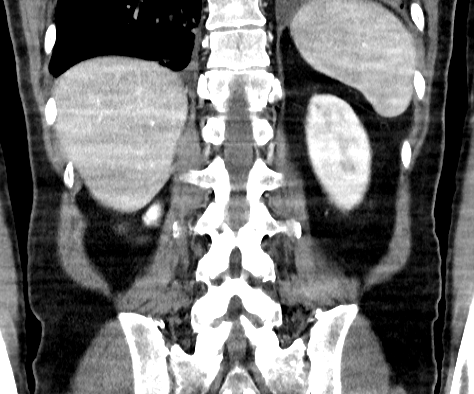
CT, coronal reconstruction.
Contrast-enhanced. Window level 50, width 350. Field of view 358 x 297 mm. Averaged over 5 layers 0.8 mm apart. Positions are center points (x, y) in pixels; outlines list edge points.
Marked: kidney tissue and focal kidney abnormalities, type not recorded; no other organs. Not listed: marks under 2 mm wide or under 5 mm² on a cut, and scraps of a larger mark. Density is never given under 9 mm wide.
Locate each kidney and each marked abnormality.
No right kidney on this image. Left kidney tissue: outline (320, 94) (333, 95) (343, 100) (349, 105) (365, 132) (369, 146) (370, 163) (368, 182) (362, 198) (349, 209) (339, 206) (331, 198) (315, 172) (309, 157) (307, 141) (308, 110) (313, 97).
No focal abnormality is marked in the left kidney on this image.